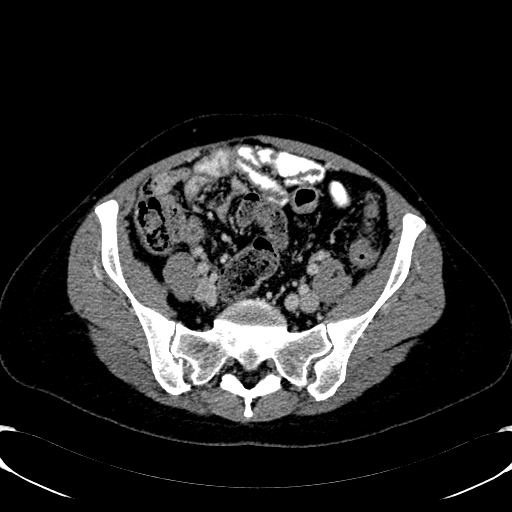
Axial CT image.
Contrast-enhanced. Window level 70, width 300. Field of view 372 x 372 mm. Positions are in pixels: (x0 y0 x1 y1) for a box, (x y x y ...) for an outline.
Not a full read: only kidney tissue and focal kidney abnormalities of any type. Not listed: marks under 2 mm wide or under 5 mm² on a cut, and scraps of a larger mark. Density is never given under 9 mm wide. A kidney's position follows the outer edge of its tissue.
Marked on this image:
This slice is about 6 cm below the level of the kidneys and shows no kidney.